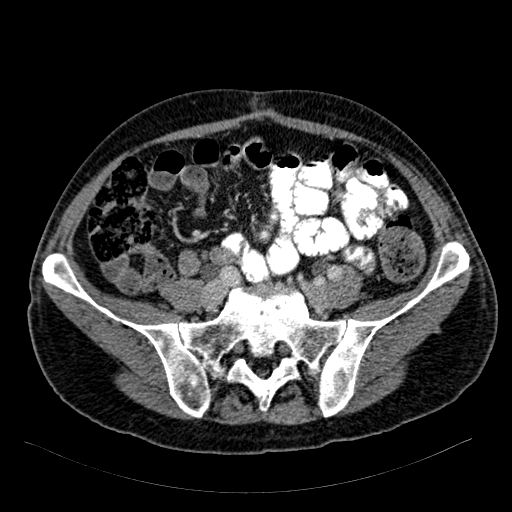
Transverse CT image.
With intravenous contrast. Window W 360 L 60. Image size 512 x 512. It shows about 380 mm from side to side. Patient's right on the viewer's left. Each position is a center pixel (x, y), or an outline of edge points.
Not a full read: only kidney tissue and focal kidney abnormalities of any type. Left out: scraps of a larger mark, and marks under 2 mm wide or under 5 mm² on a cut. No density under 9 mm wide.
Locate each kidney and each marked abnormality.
This slice is about 5 cm below the level of the kidneys and shows no kidney.